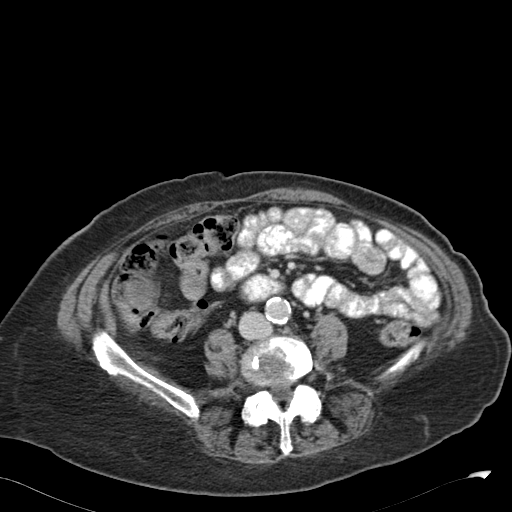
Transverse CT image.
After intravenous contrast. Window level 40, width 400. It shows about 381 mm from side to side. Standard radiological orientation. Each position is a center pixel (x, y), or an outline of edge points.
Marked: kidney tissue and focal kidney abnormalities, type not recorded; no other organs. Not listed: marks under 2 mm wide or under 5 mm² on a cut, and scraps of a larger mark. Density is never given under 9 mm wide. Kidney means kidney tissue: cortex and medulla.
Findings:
The slice lies below the level of the kidneys, by less than 3 cm; no kidney tissue is cut.